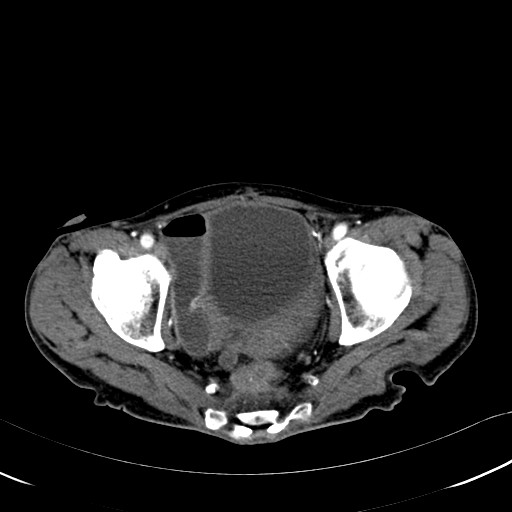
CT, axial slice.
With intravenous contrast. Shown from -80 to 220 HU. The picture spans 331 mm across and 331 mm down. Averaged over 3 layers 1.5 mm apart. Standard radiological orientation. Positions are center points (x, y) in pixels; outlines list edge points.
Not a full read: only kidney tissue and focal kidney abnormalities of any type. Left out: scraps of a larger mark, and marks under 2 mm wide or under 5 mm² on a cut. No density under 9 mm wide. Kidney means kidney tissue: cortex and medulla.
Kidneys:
The slice lies below the level of the kidneys, by roughly 17 cm; no kidney tissue is cut.